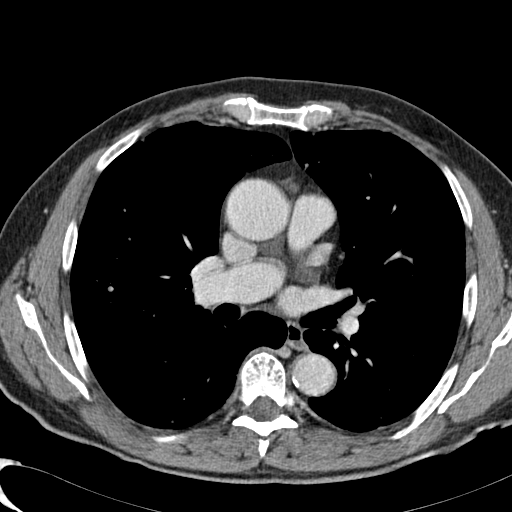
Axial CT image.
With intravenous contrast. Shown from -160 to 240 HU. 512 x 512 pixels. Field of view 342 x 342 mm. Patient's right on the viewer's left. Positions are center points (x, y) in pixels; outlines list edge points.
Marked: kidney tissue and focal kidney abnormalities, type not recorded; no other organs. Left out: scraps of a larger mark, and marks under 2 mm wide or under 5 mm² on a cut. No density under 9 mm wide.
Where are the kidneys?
No kidney is on this slice, which lies about 14 cm above the level of the kidneys.
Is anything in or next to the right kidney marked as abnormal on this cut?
No.
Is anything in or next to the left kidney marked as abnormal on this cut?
No.